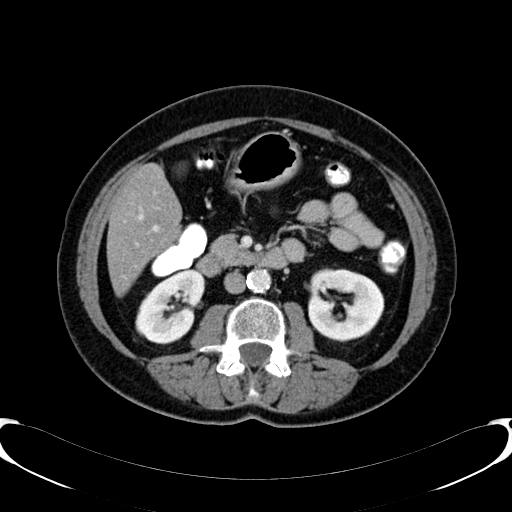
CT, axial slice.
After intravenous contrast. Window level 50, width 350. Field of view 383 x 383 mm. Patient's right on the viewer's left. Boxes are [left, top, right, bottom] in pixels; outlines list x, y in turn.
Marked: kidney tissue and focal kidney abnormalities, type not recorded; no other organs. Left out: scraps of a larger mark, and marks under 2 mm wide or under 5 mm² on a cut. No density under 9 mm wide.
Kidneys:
Right kidney tissue: outline [183, 271, 196, 271, 203, 276, 203, 294, 200, 299, 196, 303, 193, 303, 187, 300, 188, 298, 183, 291, 178, 291, 169, 300, 167, 309, 164, 312, 164, 315, 167, 318, 168, 318, 176, 315, 182, 309, 189, 307, 193, 310, 193, 324, 188, 332, 176, 341, 172, 341, 166, 344, 151, 342, 144, 337, 137, 329, 137, 319, 140, 307, 144, 300, 158, 284, 171, 276]. Left kidney tissue: outline [331, 269, 354, 272, 367, 277, 376, 284, 384, 297, 384, 310, 380, 319, 368, 333, 361, 337, 347, 341, 332, 339, 317, 331, 310, 321, 309, 302, 312, 292, 312, 277, 319, 271].
No focal abnormality is marked in either kidney on this image.